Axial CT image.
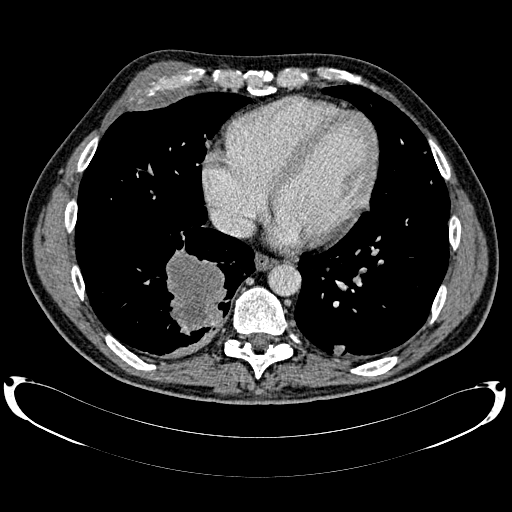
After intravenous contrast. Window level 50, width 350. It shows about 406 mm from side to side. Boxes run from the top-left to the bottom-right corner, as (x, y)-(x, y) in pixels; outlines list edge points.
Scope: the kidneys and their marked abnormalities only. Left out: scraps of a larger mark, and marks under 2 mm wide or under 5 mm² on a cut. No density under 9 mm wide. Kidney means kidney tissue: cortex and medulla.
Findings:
No kidney is on this slice, which lies roughly 9 cm above the level of the kidneys.